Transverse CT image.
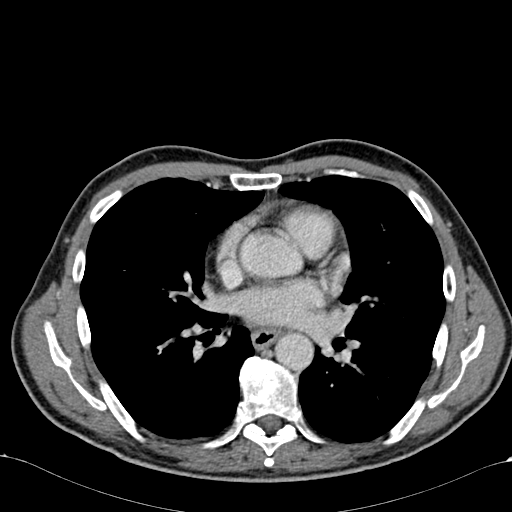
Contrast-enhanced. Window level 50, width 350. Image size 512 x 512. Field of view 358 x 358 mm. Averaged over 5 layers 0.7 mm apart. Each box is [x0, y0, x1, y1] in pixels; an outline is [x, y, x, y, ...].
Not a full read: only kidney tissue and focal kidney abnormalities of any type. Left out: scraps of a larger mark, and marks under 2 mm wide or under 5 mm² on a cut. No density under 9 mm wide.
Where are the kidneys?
No kidney is on this slice, which lies roughly 13 cm above the level of the kidney.
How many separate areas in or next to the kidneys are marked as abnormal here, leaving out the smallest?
None.